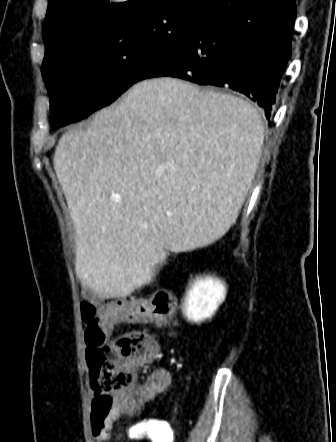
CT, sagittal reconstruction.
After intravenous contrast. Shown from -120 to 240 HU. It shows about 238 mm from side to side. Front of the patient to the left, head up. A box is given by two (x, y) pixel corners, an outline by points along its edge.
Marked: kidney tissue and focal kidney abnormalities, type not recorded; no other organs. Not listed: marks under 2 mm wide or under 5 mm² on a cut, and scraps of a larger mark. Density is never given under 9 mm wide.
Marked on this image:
Right kidney tissue: outline (204, 277) (215, 277) (221, 279) (224, 282) (223, 284) (227, 288) (223, 297) (223, 302) (215, 310) (215, 313) (211, 318) (204, 322) (190, 322) (183, 313) (186, 305) (185, 300) (188, 295) (187, 292) (190, 289) (189, 286) (193, 280).
The right kidney shows no marked abnormality here.